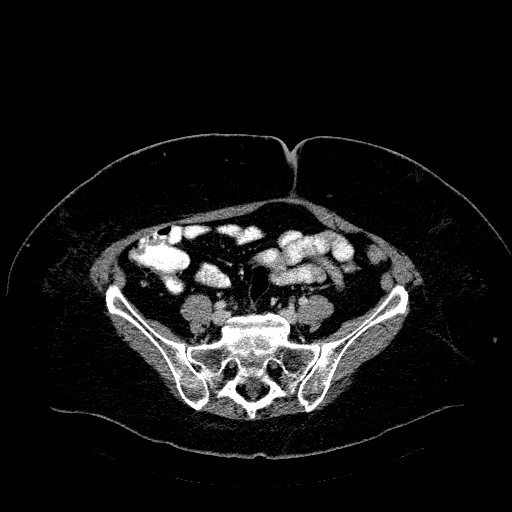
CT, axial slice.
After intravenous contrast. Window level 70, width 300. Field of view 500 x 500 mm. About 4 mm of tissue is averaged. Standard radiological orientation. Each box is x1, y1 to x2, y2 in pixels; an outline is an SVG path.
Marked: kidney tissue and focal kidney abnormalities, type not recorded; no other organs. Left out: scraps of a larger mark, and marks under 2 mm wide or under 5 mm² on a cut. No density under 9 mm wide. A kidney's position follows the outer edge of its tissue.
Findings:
This slice is roughly 9 cm below the level of the kidneys and shows no kidney.